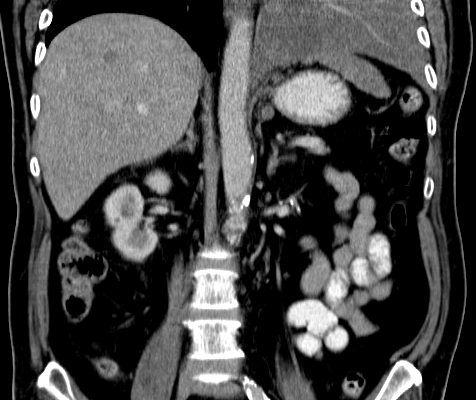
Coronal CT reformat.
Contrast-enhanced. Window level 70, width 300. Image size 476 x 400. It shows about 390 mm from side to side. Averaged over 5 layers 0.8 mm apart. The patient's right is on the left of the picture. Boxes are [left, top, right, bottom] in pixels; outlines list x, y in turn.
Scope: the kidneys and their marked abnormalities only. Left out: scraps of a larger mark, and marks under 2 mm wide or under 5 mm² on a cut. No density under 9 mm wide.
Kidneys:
Right kidney tissue: in two parts, outline [127, 184, 134, 185, 139, 190, 143, 199, 142, 219, 140, 226, 142, 228, 144, 228, 146, 226, 152, 227, 157, 233, 156, 248, 152, 254, 150, 254, 142, 262, 131, 261, 119, 252, 113, 242, 114, 230, 108, 223, 104, 211, 104, 206, 108, 198, 120, 187] and outline [155, 172, 164, 173, 169, 179, 170, 185, 169, 189, 167, 191, 165, 192, 154, 191, 148, 186, 147, 178]. The left kidney is not seen on this cut.
Focal lesion of the right kidney, at [115, 217, 120, 222]; under 5 mm on this cut. Focal lesion of the right kidney, at [122, 211, 128, 216]; seen only at its margin on this cut.
Summary: two marked focal lesions.